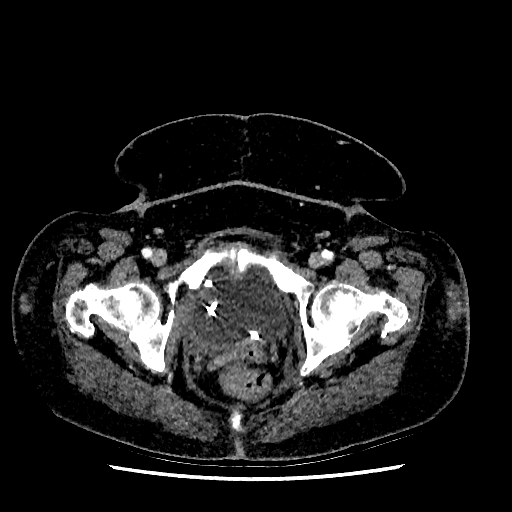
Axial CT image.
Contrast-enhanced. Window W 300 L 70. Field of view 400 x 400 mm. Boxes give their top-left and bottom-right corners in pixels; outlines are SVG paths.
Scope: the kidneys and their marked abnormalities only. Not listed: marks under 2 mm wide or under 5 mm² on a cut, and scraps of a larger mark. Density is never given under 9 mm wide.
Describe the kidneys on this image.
The slice lies below the level of the kidneys, by roughly 15 cm; no kidney tissue is cut.